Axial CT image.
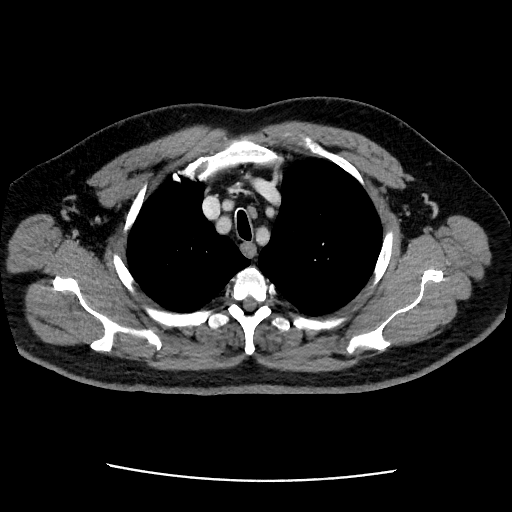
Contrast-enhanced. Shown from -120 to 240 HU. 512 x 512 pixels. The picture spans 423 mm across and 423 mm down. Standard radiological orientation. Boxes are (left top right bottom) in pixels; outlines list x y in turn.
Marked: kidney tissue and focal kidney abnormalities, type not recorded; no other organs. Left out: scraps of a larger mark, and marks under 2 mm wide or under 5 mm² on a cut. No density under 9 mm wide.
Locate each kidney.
The slice lies above the level of the kidneys, by roughly 23 cm; no kidney tissue is cut.
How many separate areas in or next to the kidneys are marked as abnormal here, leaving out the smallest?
None.